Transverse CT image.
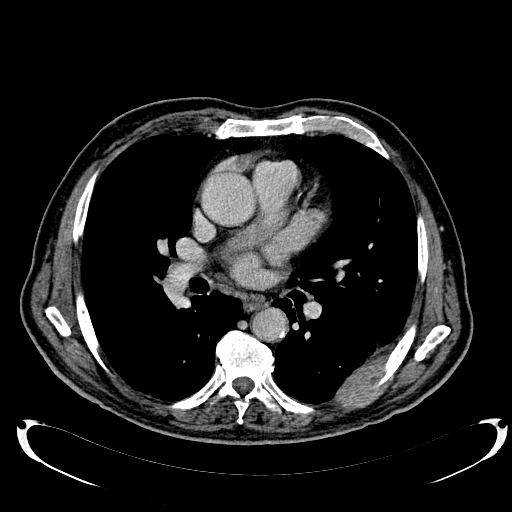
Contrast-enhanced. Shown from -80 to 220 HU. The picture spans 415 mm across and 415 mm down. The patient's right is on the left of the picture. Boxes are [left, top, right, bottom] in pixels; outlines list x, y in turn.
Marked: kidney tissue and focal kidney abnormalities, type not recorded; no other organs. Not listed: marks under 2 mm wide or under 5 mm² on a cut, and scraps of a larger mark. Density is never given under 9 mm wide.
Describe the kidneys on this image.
This slice is about 17 cm above the level of the kidneys and shows no kidney.